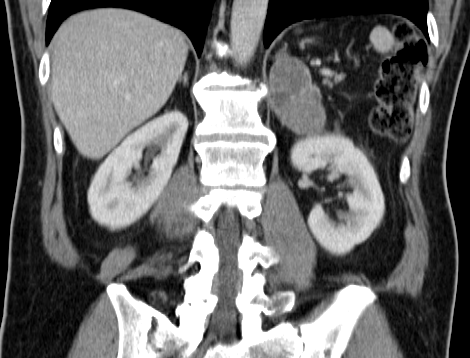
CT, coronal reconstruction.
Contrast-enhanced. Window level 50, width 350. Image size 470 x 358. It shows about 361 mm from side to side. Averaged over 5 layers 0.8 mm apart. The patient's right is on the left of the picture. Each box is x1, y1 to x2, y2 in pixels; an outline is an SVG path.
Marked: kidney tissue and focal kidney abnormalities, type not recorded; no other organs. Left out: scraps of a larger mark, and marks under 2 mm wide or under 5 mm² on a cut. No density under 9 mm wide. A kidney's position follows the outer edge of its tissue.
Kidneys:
Right kidney tissue: outline M173 109H178L185 116L188 121V127L182 140L179 157L172 170L167 185L162 193L147 212L132 224L119 229H111L105 225L100 224L93 217L90 211V205L88 201V192L96 171L99 169V167L102 165L108 156L120 146L129 135H131L134 131H136L152 119Z. Left kidney tissue: outline M319 135H339L349 139L356 147L361 150L369 160L377 175L384 198V214L378 227L366 240L358 244L348 253L341 255L329 252L318 242L310 229L309 215L311 209L317 204L323 208L331 220L336 223L338 222L340 220V216L347 213L349 210L347 198L348 194L352 191L353 188L352 183L345 174L338 171L331 172L326 167H325L316 170L313 173H305L294 167L292 162V150L294 145L298 141L309 137H316Z.
No focal lesion is recorded in either kidney on this cut.